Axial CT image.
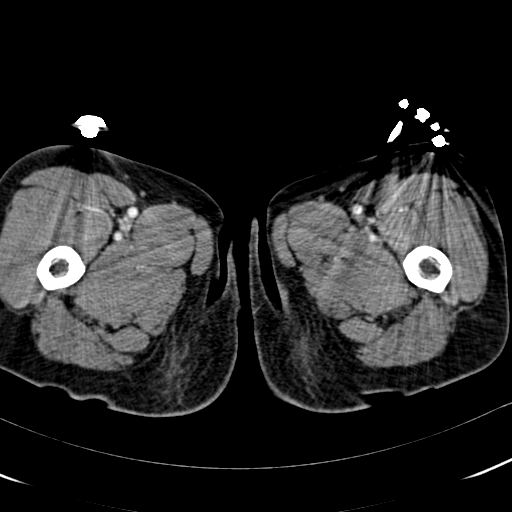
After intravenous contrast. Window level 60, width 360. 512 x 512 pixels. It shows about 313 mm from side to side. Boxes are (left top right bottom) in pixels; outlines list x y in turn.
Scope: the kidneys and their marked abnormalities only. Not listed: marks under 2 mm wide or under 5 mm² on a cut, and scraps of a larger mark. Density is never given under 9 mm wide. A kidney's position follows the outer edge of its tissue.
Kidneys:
This slice is about 25 cm below the level of the kidneys and shows no kidney.